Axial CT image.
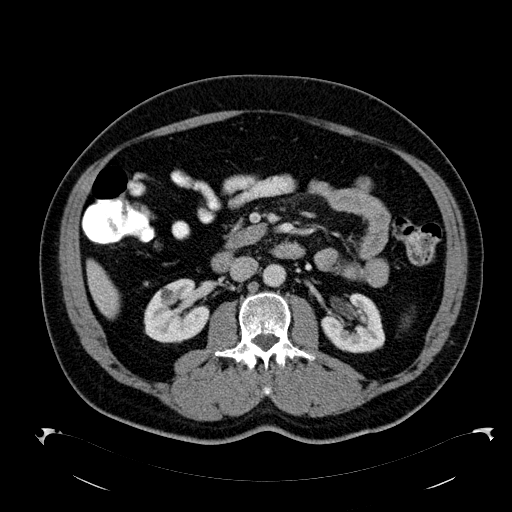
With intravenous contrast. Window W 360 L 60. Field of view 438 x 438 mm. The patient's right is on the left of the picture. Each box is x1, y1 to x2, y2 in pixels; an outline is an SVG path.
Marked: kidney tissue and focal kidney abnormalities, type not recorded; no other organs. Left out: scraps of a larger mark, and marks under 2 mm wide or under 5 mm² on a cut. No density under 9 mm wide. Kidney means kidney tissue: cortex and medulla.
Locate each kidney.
Right kidney tissue: outline M182 279L192 281L193 289L187 297L184 299L177 300L169 309L173 311L179 318L182 319L185 318L195 308L208 307L206 323L202 331L194 337L180 341L159 342L148 336L145 332V313L147 305L159 293L163 301L165 302L171 300L173 298L172 297L175 295L174 293L167 286Z; the slice crosses its middle third. Left kidney x1=320 y1=292 x2=386 y2=354, cut through its middle third.
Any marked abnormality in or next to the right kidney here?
Yes. 1.4 x 1.2 cm focal abnormality of the right kidney, anterior part, at x1=159 y1=286 x2=176 y2=303; about 20 HU inside, darker than the nearby kidney tissue (about 120 HU).
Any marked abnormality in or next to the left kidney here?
No. No focal abnormality is marked in the left kidney on this image.